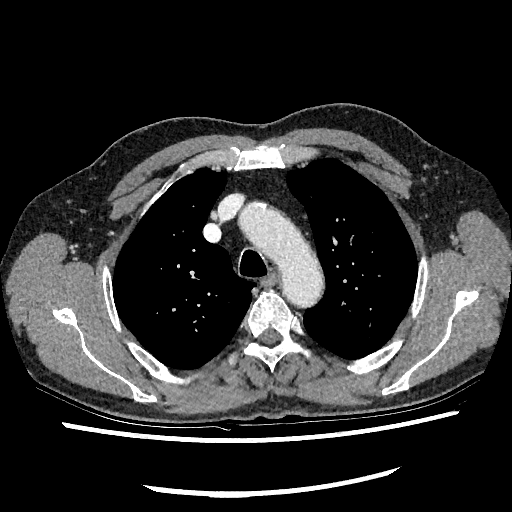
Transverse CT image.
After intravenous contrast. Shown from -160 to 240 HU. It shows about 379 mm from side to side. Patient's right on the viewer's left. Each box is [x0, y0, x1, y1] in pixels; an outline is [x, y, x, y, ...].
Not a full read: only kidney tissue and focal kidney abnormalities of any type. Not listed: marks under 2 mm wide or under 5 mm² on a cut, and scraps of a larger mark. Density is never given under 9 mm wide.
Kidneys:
This slice is about 22 cm above the level of the kidneys and shows no kidney.